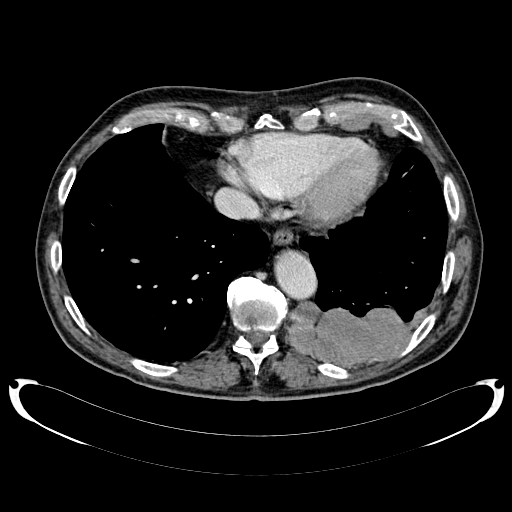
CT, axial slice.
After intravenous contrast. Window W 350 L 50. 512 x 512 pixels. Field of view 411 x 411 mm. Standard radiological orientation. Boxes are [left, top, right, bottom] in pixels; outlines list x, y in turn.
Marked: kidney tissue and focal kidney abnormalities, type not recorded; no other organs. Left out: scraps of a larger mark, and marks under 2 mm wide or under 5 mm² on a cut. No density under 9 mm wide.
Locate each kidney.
No kidney is on this slice, which lies about 6 cm above the level of the kidneys.
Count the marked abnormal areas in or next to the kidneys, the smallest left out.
None.